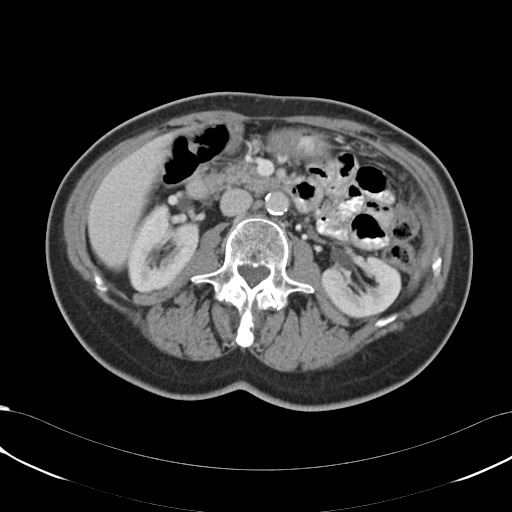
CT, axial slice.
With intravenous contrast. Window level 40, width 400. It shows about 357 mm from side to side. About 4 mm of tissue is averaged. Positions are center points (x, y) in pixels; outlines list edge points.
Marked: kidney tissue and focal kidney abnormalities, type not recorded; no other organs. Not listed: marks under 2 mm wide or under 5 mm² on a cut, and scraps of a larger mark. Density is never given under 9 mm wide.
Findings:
Right kidney tissue: outline (161, 205) (165, 205) (168, 208) (169, 230) (174, 232) (182, 225) (195, 225) (198, 228) (198, 242) (196, 243) (196, 248) (191, 260) (186, 265) (181, 274) (171, 284) (166, 285) (162, 288) (156, 288) (152, 292) (141, 292) (136, 290) (131, 283) (131, 278) (129, 277) (129, 255) (131, 254) (133, 241) (135, 240) (136, 234) (138, 233) (143, 221) (151, 213) (153, 209) (156, 207) (160, 207). Left kidney tissue: outline (371, 257) (386, 262) (388, 265) (390, 265) (399, 272) (401, 278) (401, 289) (399, 294) (397, 295) (396, 300) (380, 314) (377, 314) (376, 316) (363, 318) (351, 317) (348, 314) (343, 313) (331, 300) (330, 296) (327, 293) (326, 286) (324, 285) (323, 274) (324, 271) (329, 270) (330, 268) (336, 268) (337, 270) (341, 271) (341, 273) (345, 277) (349, 278) (350, 287) (355, 293) (365, 293) (369, 288) (372, 288) (376, 284) (376, 281) (374, 280) (372, 274) (368, 270) (367, 258), cut through its mid portion.
No lesion is recorded in either kidney on this cut.